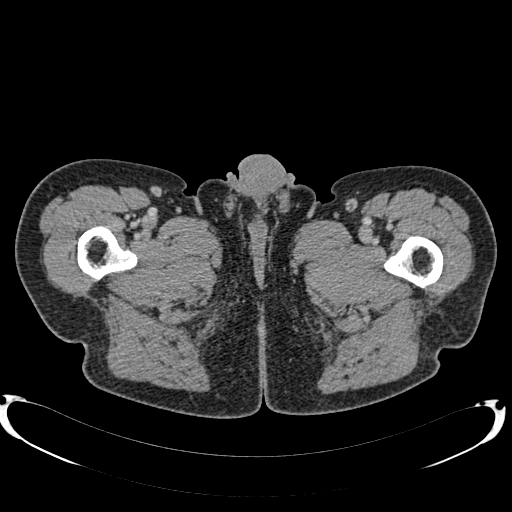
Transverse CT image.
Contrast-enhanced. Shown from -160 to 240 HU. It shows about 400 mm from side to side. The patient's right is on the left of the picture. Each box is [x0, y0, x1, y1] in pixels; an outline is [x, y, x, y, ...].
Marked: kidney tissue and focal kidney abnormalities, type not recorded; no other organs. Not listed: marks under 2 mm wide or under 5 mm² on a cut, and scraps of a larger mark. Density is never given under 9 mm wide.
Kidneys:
No kidney is on this slice, which lies about 25 cm below the level of the kidneys.